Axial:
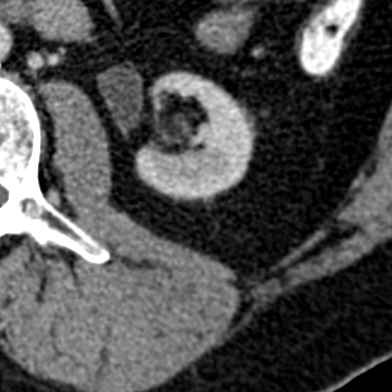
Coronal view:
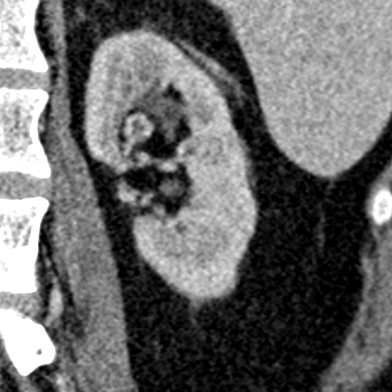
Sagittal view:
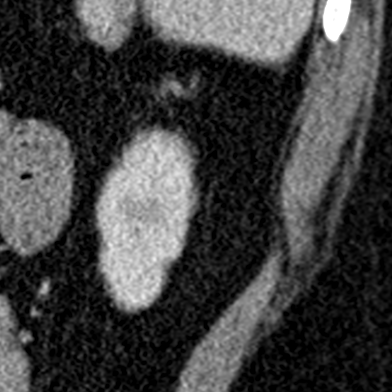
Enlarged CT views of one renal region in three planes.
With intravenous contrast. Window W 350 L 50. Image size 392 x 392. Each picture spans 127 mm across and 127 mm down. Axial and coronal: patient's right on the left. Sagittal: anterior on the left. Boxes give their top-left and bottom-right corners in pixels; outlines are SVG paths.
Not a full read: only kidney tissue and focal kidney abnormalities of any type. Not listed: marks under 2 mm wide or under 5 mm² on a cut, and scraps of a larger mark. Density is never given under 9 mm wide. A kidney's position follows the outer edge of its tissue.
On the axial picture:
Left kidney tissue: x1=133 y1=68 x2=259 y2=205.
The left kidney shows no marked lesion here.
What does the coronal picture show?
Left kidney x1=79 y1=25 x2=261 y2=305.
The left kidney shows no marked lesion here.
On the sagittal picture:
Left kidney x1=92 y1=125 x2=199 y2=313.
No focal abnormality is marked in the left kidney on this image.